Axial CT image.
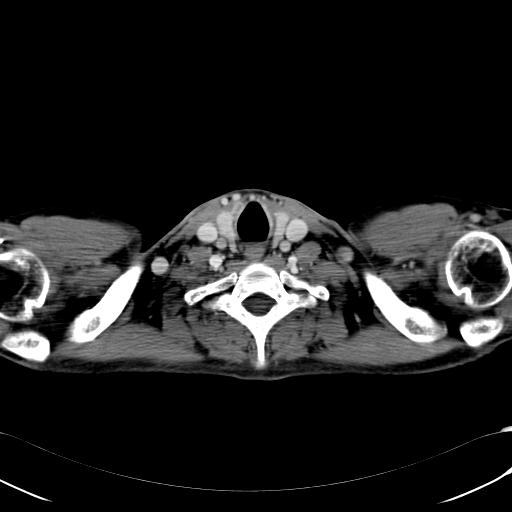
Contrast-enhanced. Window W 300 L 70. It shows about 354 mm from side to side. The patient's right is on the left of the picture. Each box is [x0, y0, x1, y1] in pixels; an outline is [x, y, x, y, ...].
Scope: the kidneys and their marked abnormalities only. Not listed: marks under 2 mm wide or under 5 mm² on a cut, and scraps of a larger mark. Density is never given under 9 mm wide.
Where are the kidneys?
No kidney is on this slice, which lies about 31 cm above the level of the kidneys.
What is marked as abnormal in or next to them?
None.